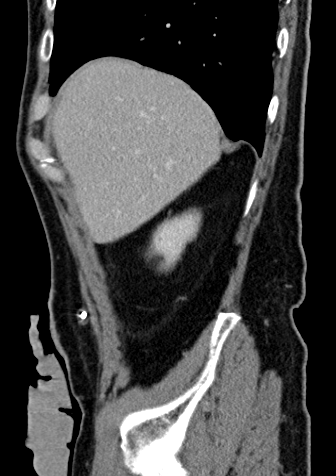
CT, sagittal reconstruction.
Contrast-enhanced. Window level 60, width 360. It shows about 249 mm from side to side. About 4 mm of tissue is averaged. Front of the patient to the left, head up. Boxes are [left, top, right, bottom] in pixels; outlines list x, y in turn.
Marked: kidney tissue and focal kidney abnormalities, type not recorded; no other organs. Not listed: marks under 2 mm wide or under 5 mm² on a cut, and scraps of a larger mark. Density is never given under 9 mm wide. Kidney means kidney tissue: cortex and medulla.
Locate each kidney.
The right renal parenchyma is at [149, 210, 202, 269].
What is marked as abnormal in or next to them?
- Focal abnormality of the right kidney, at [152, 255, 157, 262]; under 5 mm on this cut.